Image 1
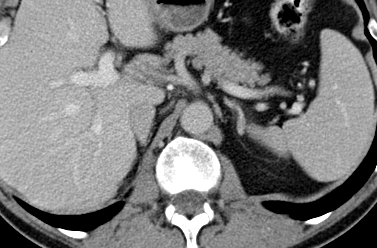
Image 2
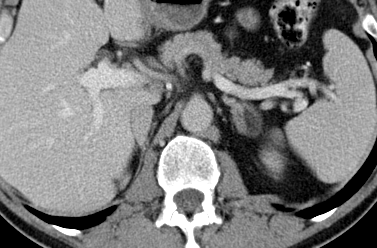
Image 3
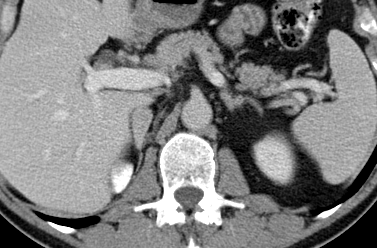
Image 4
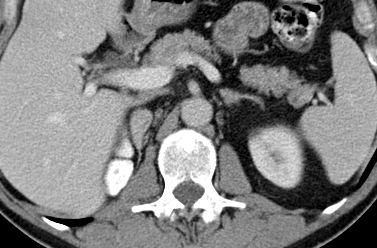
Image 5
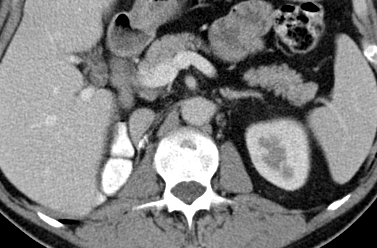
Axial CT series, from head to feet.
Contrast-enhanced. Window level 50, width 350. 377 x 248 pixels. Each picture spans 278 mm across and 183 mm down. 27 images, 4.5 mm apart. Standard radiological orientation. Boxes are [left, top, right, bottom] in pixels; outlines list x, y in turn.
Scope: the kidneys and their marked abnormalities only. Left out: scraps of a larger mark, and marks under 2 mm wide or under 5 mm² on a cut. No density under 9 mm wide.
Left kidney: first seen on image 2. On image 3, left kidney [251, 136, 295, 185].
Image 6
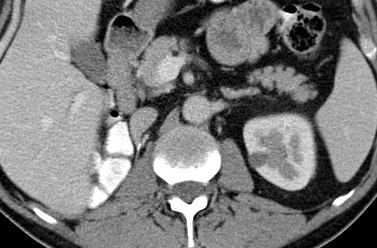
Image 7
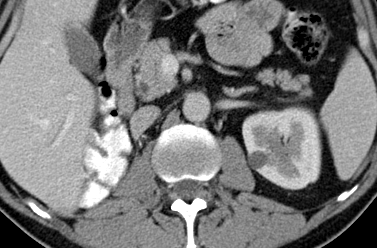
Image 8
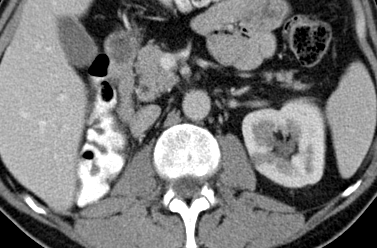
On image 7, left kidney outline [287, 108, 302, 108, 311, 112, 313, 117, 316, 119, 317, 129, 319, 130, 319, 176, 313, 183, 308, 184, 306, 187, 301, 189, 283, 188, 280, 185, 277, 185, 263, 177, 256, 169, 267, 164, 270, 161, 270, 156, 261, 151, 253, 152, 248, 154, 242, 133, 243, 123, 245, 119, 249, 118, 250, 116, 260, 112, 280, 112, 284, 111]. The left kidney has a lesion of 17 mm, medial upper third, seen from image 6 to 8; on image 7 it is at [247, 150, 271, 170]; about 20 HU inside, close to water in density.
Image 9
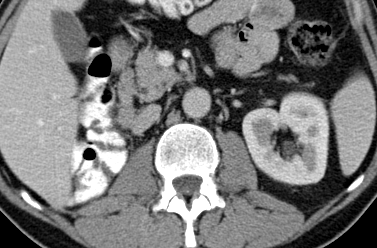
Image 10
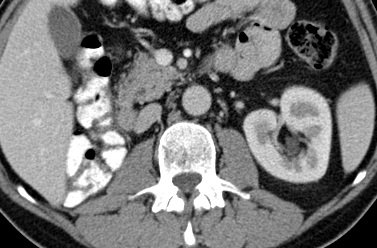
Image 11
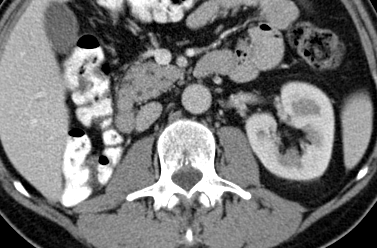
Image 10: left kidney [241, 84, 334, 185].
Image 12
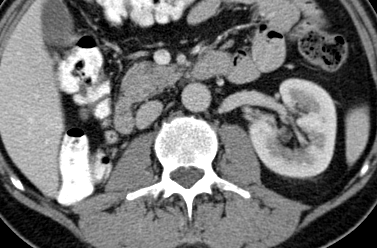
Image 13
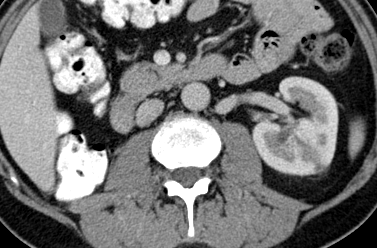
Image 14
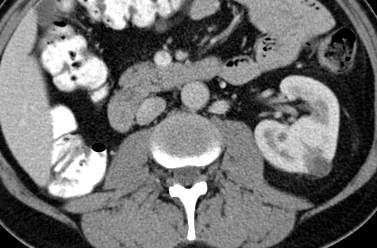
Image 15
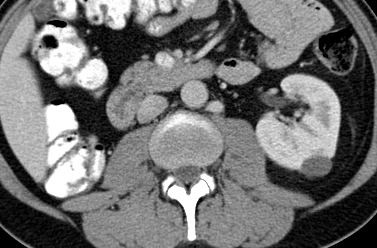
Image 12: left kidney [248, 76, 338, 180]. A lesion on the left continues beyond image 15.
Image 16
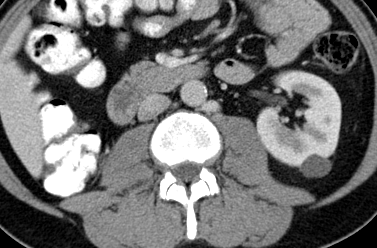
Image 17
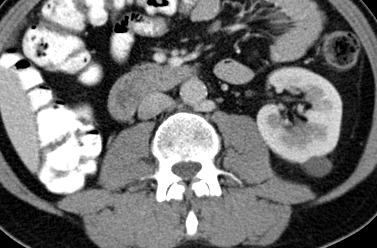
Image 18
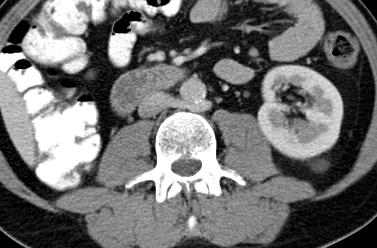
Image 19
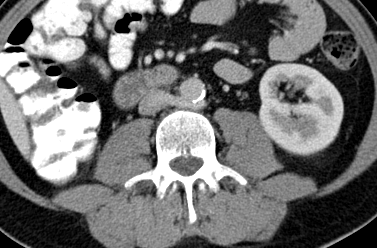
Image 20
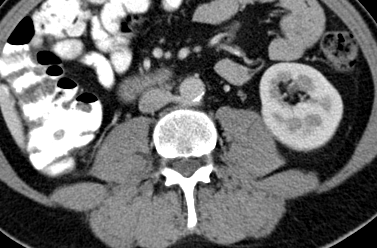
On image 19, left kidney [257, 61, 346, 157]. Lesion of the left kidney, posterior middle third, 25 mm, seen from image 13 to 18; on image 15 it is at [299, 154, 334, 178]; about 25 HU inside, lower than the kidney tissue beside it (about 145 HU).
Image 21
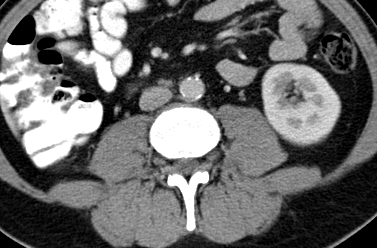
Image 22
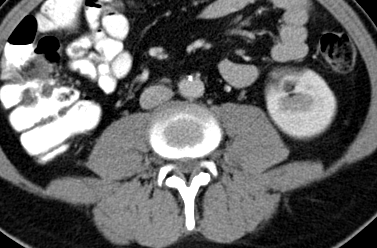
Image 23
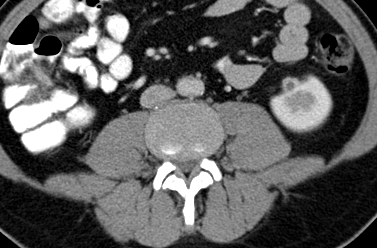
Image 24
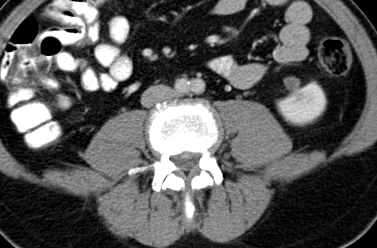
Image 23: left kidney [269, 74, 334, 134]. A lesion on the left continues beyond image 24.
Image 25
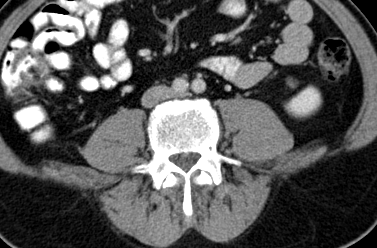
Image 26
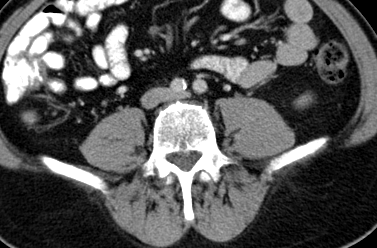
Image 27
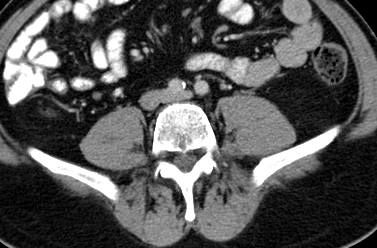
On image 26, left kidney [295, 92, 314, 109]. The left kidney has a lesion of 13 mm, anteromedial lower third, seen from image 21 to 25; on image 24 it is at [282, 76, 300, 90]; attenuation near 30 HU, lower than the kidney tissue beside it (about 100 HU). The left kidney ends on image 26.
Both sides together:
There is no right kidney.
Left kidney: about 12.5 cm long, about 240 mL of kidney tissue, three marked lesions seen on these images.